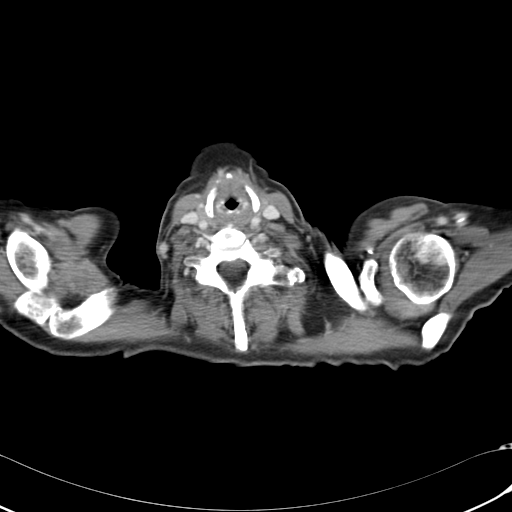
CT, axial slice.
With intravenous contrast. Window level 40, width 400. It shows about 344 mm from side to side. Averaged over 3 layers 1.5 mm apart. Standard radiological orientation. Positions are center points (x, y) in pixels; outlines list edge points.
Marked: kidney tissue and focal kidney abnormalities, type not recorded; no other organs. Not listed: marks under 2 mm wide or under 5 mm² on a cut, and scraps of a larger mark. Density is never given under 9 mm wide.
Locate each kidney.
The slice lies above the level of the kidneys, by roughly 25 cm; no kidney tissue is cut.
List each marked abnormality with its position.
None.